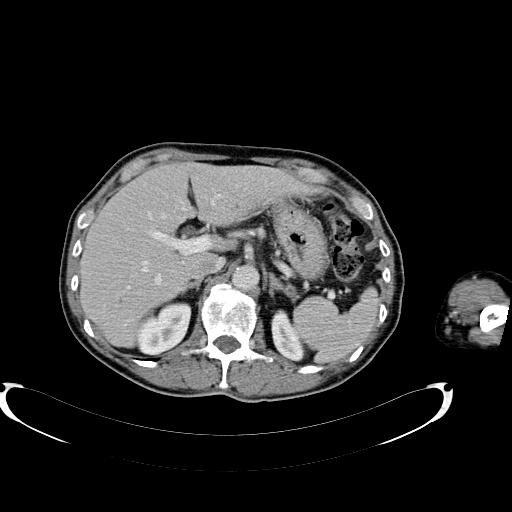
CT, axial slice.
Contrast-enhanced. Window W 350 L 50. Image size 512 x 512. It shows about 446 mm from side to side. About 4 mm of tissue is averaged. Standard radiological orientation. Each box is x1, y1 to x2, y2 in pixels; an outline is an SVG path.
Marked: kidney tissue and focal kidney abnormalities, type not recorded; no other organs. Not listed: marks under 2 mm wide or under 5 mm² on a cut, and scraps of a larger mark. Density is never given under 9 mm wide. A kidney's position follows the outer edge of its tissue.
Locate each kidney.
Right kidney tissue: outline M175 303H186L190 306L192 311L190 323L183 340L173 348L163 353L157 355L143 354L140 350L139 344V333L143 324L149 317L158 318L159 314L165 306Z; the slice crosses its upper pole. Left kidney tissue: outline M279 311H283L286 314L299 340L303 343L304 356L301 361H294L285 358L277 351L275 347L271 323L272 318Z, at the level of its upper pole.
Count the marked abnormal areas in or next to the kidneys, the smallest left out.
None.
No lesion is recorded in either kidney on this cut.